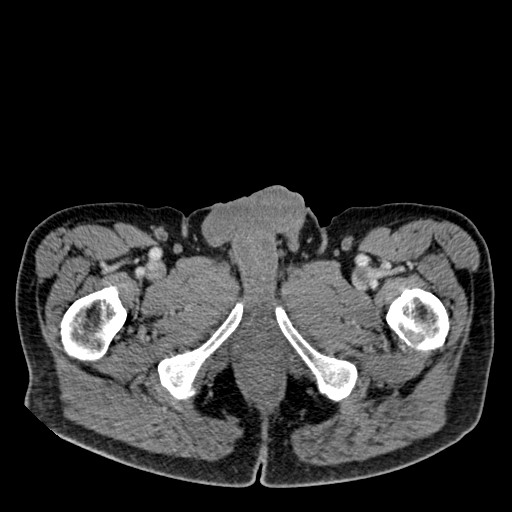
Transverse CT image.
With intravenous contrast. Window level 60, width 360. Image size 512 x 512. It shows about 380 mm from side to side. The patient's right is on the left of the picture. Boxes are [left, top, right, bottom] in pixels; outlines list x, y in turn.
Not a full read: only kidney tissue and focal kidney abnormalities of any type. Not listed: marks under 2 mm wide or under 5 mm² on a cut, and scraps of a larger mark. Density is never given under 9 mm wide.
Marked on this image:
This slice is about 21 cm below the level of the kidney and shows no kidney.